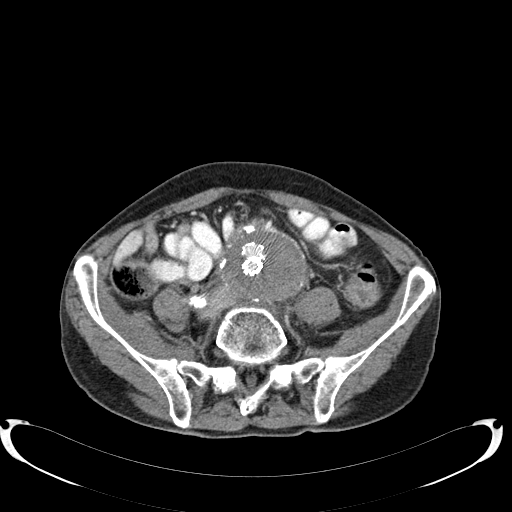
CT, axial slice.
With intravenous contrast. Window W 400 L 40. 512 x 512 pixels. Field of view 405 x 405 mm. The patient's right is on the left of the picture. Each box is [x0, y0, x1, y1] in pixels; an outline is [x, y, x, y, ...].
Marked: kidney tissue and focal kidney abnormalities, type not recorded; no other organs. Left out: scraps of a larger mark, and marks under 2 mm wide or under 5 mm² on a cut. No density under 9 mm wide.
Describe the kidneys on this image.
No kidney is on this slice, which lies about 4 cm below the level of the kidney.